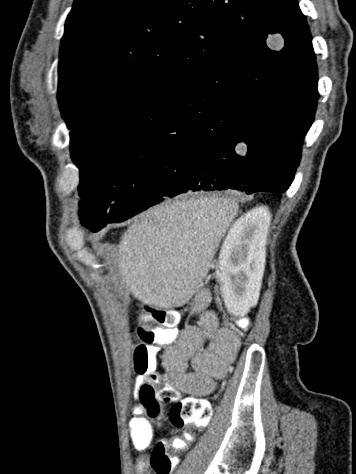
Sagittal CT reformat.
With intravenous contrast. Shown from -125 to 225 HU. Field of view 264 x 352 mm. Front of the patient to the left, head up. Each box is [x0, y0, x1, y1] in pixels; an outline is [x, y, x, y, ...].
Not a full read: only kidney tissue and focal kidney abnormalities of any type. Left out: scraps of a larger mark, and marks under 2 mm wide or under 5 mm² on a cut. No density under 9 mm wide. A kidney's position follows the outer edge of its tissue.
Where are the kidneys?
Left kidney tissue: [216, 206, 273, 319].
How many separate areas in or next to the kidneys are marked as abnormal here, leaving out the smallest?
None.
No lesion is recorded in the left kidney on this cut.